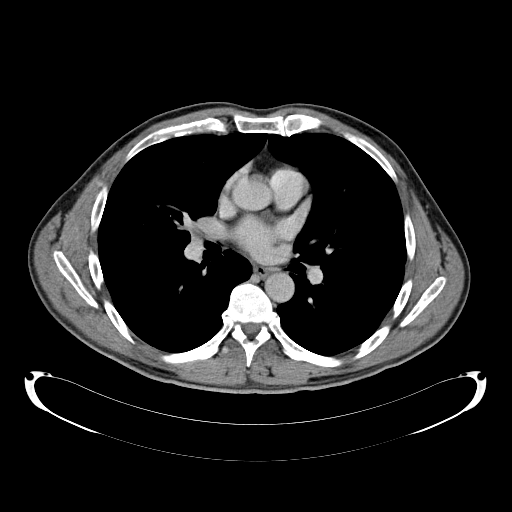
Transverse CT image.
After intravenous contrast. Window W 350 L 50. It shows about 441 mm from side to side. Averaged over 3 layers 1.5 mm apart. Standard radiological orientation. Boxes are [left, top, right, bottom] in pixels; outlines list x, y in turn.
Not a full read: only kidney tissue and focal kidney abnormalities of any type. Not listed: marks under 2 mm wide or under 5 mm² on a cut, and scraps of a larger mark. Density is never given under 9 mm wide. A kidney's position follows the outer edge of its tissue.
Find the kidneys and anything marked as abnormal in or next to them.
The slice lies above the level of the kidneys, by roughly 15 cm; no kidney tissue is cut.